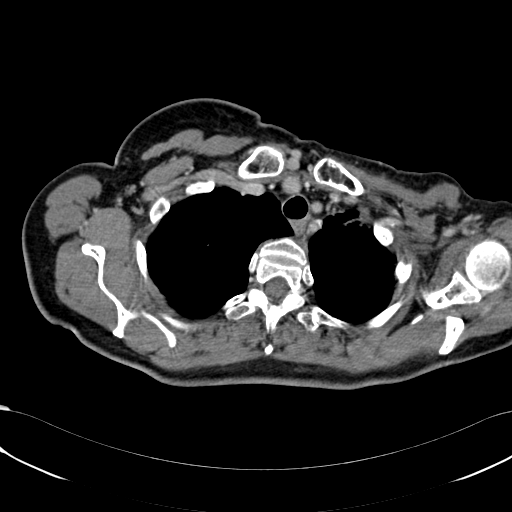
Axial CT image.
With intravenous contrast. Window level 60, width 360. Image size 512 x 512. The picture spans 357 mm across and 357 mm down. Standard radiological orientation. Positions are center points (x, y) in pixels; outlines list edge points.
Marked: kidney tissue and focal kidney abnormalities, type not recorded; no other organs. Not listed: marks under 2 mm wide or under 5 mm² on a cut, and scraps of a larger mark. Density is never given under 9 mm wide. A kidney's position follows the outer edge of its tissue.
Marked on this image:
No kidney is on this slice, which lies about 25 cm above the level of the kidneys.